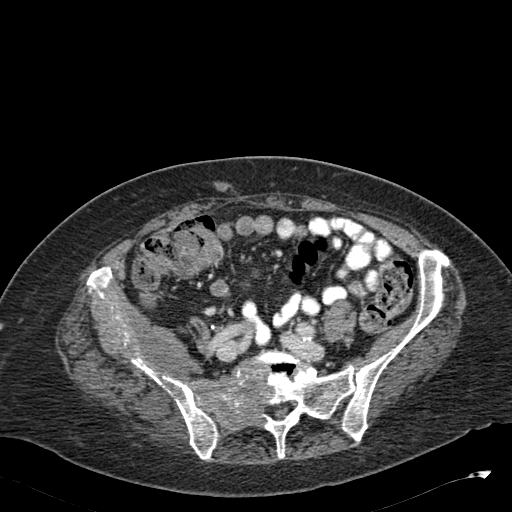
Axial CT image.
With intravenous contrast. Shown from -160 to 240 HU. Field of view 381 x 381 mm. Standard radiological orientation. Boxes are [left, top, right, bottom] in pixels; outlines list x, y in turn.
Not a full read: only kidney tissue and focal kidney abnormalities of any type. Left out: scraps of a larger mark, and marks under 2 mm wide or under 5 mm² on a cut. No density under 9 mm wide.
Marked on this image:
No kidney is on this slice, which lies about 5 cm below the level of the kidneys.